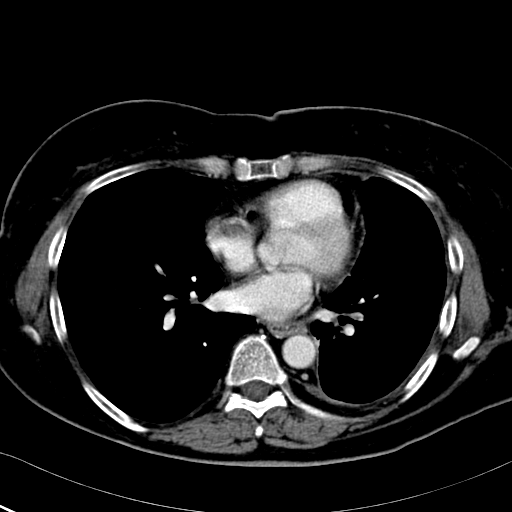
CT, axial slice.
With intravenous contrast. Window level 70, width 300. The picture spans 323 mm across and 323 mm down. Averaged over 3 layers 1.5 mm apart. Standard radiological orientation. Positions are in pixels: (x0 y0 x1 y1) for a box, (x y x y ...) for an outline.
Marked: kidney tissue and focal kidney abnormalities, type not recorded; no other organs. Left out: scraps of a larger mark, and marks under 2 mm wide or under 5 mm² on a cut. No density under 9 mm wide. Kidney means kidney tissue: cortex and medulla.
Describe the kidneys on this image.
The slice lies above the level of the kidneys, by about 11 cm; no kidney tissue is cut.